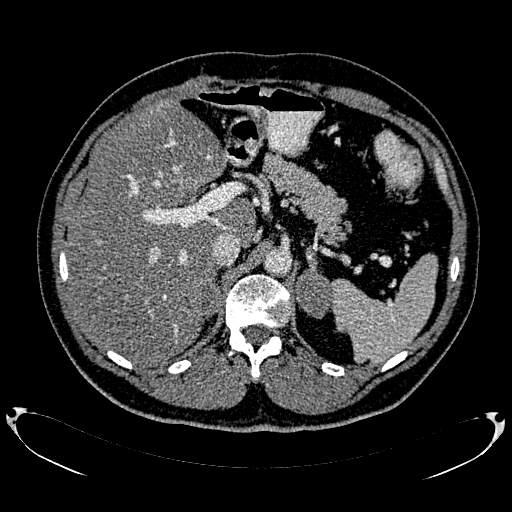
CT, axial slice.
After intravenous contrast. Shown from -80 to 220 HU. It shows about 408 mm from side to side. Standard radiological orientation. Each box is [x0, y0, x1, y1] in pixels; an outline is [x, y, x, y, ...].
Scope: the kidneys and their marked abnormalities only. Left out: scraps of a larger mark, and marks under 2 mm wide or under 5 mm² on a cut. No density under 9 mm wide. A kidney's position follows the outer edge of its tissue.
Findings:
The slice lies above the level of the kidneys, by less than 3 cm; no kidney tissue is cut.